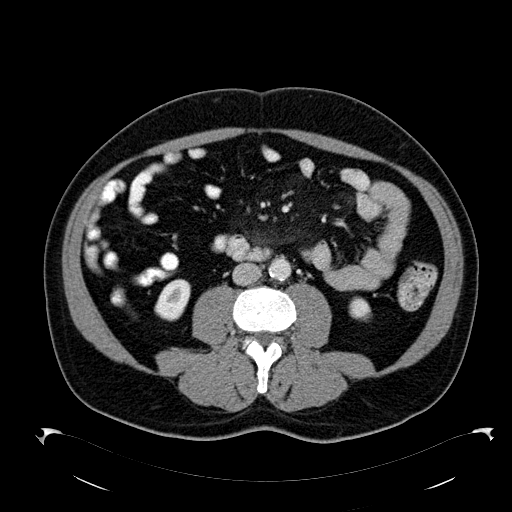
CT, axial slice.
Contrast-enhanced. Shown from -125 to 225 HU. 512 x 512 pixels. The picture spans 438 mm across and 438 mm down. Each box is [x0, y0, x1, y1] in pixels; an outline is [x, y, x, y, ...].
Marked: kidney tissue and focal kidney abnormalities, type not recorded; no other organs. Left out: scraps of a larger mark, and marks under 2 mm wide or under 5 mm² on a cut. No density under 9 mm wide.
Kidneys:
Right kidney tissue: [154, 278, 192, 322]; the slice crosses its lower pole. Left kidney tissue: [347, 297, 372, 320]; the slice crosses its lower pole.
No focal abnormality is marked in either kidney on this image.